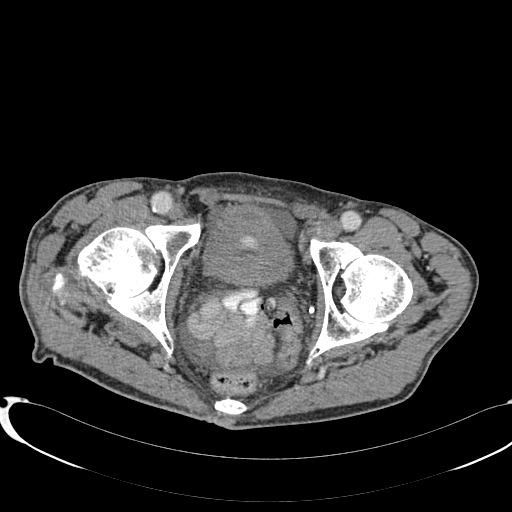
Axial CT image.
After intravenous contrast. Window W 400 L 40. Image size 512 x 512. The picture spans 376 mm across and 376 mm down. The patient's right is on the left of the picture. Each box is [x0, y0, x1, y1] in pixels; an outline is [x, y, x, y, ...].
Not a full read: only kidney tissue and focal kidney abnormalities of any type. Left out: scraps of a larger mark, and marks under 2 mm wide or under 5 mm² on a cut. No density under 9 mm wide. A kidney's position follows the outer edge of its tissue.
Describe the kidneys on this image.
The slice lies below the level of the kidneys, by about 18 cm; no kidney tissue is cut.